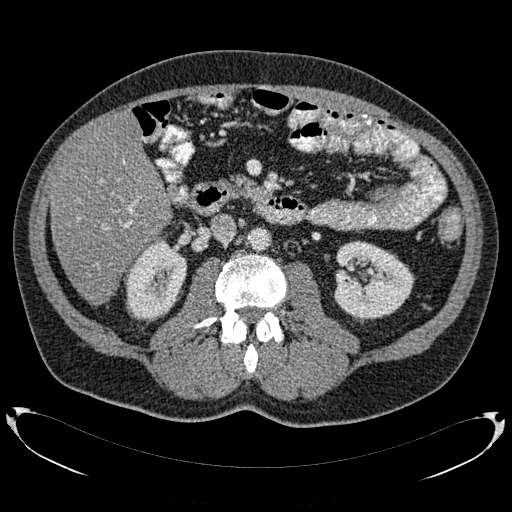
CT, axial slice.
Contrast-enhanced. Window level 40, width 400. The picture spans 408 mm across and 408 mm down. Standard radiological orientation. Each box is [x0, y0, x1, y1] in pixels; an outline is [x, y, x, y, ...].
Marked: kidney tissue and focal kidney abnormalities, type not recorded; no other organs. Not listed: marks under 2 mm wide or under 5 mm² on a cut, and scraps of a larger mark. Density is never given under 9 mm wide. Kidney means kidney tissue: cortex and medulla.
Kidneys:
The right renal parenchyma is at [125, 239, 189, 319]; the slice crosses its upper pole. Left kidney [333, 239, 416, 320], at the level of its mid portion.
No focal lesion is recorded in either kidney on this cut.